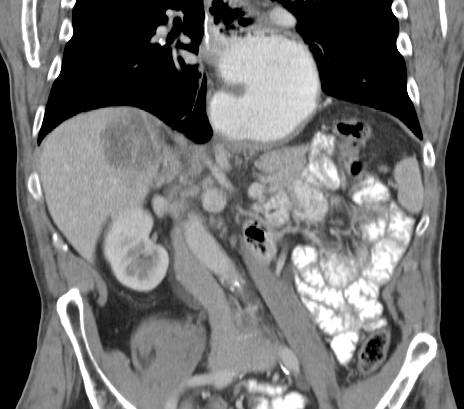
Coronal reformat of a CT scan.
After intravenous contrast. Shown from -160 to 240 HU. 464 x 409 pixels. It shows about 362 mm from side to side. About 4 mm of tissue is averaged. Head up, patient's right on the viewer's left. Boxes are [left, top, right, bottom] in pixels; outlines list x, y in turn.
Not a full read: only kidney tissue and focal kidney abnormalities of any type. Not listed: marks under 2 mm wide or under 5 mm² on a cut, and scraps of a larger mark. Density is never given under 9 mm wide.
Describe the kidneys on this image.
Right kidney tissue: [102, 205, 171, 294]. No left kidney on this image.
The right kidney shows no marked focal lesion here.